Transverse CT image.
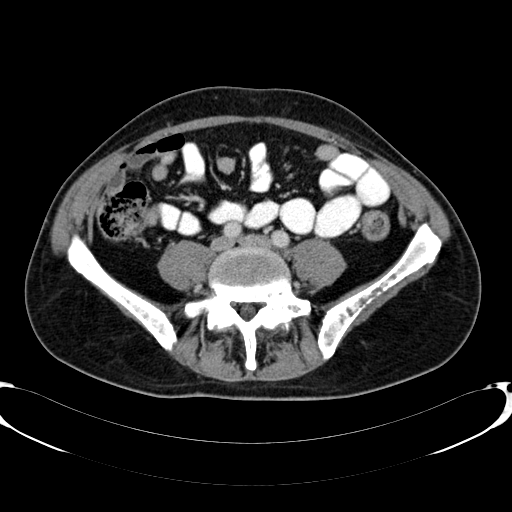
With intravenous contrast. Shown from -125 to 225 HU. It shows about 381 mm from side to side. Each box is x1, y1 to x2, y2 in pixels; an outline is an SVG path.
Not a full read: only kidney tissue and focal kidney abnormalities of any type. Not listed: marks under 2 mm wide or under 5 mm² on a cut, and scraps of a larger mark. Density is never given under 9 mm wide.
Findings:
This slice is roughly 5 cm below the level of the kidneys and shows no kidney.